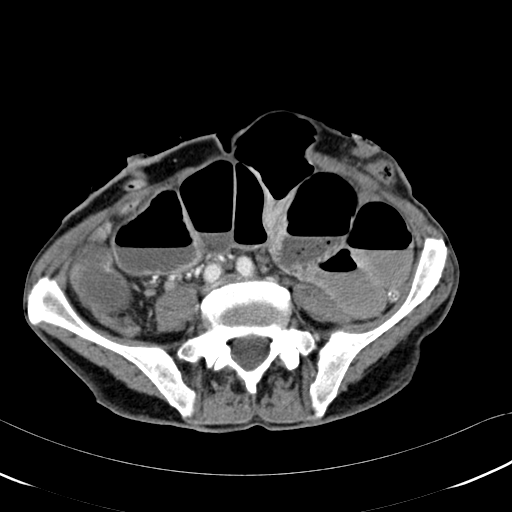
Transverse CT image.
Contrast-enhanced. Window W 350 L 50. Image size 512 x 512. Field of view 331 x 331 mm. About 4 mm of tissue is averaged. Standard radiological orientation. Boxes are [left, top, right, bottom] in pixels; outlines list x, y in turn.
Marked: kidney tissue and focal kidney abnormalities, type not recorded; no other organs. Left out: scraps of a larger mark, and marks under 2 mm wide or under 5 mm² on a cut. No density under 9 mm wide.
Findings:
No kidney is on this slice, which lies roughly 8 cm below the level of the kidneys.